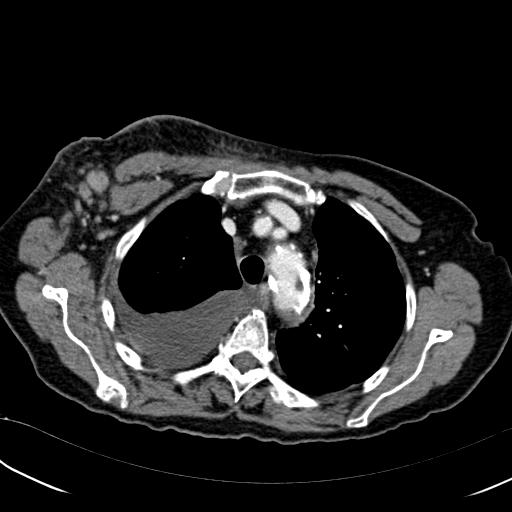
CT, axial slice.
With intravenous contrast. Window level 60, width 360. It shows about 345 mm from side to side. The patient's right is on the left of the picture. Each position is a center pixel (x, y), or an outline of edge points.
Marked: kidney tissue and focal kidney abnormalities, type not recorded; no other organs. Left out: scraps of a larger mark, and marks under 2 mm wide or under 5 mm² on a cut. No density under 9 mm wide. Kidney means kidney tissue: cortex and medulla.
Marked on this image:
This slice is about 19 cm above the level of the kidney and shows no kidney.